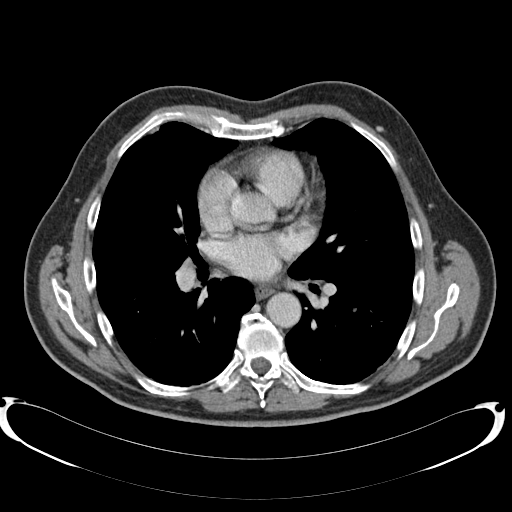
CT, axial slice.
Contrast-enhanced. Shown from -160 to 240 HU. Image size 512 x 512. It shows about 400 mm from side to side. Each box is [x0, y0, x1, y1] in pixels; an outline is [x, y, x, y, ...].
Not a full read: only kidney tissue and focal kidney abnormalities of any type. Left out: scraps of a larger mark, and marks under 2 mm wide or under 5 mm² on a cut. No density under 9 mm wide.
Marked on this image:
This slice is about 11 cm above the level of the kidneys and shows no kidney.